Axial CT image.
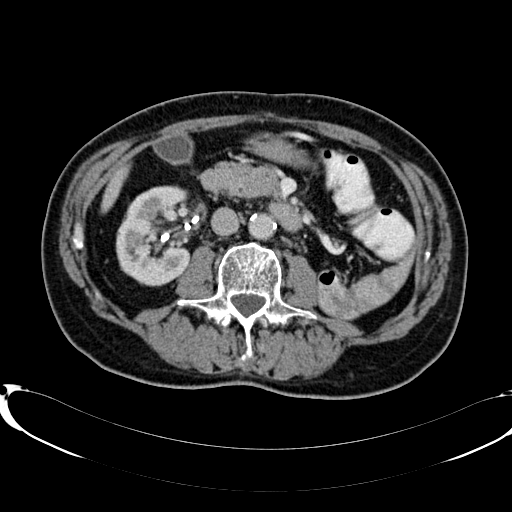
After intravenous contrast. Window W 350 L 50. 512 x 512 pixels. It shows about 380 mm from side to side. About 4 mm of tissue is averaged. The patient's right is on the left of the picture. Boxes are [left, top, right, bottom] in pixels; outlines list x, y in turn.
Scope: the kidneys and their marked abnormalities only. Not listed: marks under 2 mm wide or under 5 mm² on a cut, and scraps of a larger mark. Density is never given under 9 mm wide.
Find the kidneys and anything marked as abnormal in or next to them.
The right renal parenchyma is at [114, 185, 192, 289]; the slice crosses its mid portion. The left kidney is absent.
- Abnormality of the right kidney, at [115, 230, 122, 237]; smaller than 5 mm in this plane.
- Abnormality of the right kidney, at [129, 250, 136, 256]; smaller than 5 mm in this plane.
- Right renal abnormality, at [132, 254, 140, 262]; seen only at its margin on this cut.